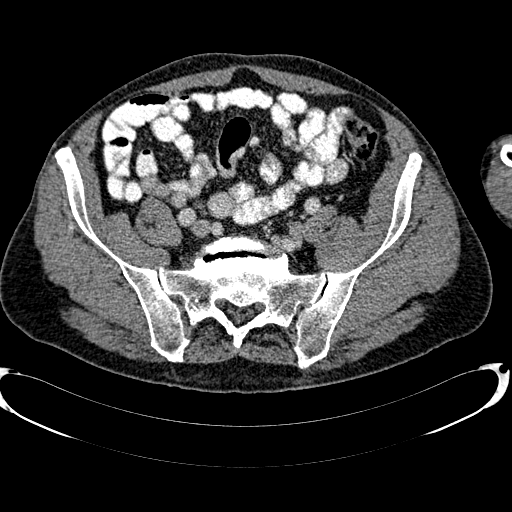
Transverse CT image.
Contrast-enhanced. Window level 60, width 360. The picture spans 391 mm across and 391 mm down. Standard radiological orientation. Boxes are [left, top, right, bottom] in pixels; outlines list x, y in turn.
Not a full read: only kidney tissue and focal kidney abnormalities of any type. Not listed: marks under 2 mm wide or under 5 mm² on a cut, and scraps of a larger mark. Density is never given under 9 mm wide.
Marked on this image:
This slice is about 7 cm below the level of the kidneys and shows no kidney.